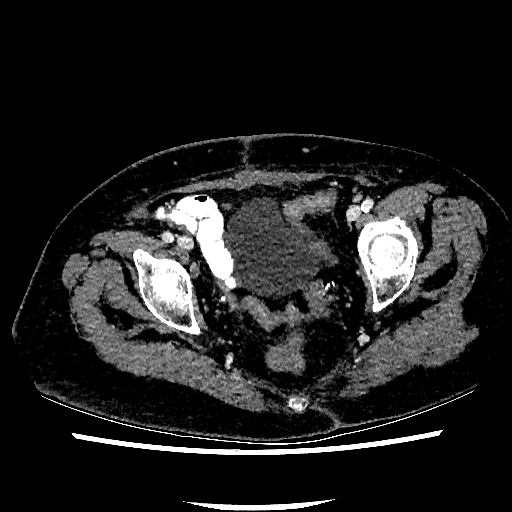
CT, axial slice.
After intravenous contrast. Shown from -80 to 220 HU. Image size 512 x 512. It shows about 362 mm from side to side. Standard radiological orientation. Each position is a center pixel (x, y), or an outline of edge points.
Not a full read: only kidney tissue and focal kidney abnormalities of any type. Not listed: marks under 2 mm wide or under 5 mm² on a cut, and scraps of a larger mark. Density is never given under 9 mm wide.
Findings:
The slice lies below the level of the kidneys, by roughly 13 cm; no kidney tissue is cut.